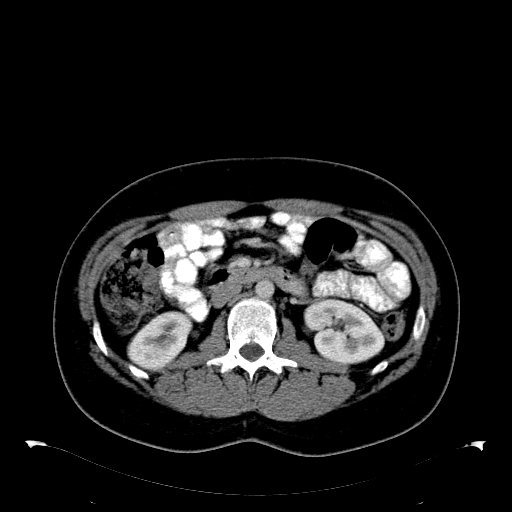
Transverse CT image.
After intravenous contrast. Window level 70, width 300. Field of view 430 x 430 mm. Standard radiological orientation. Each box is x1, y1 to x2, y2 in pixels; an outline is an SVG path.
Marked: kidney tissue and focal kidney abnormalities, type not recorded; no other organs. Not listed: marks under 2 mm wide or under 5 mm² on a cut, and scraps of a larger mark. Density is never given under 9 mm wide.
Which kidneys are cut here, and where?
Right kidney tissue: x1=127 y1=310 x2=194 y2=372, cut through its lower pole. The left renal parenchyma is at x1=303 y1=298 x2=387 y2=366.
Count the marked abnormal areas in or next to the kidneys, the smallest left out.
None.
No focal abnormality is marked in either kidney on this image.